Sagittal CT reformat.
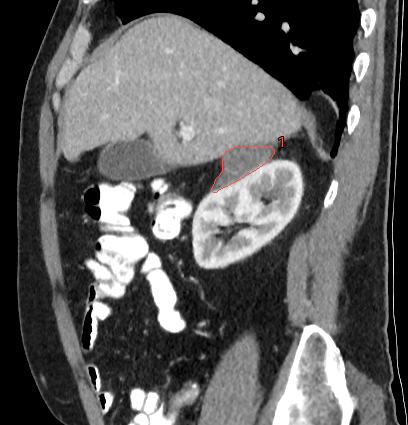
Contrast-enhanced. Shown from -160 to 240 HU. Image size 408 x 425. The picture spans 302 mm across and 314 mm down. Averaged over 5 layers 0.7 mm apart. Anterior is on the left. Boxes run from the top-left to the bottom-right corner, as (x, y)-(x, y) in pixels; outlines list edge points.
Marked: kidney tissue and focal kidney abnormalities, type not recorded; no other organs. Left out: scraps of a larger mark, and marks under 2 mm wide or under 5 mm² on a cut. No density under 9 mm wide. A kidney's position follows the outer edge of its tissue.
Right kidney tissue: outline (278, 160) (295, 162) (302, 174) (302, 198) (300, 201) (300, 205) (292, 220) (278, 236) (249, 257) (221, 269) (205, 270) (200, 268) (197, 265) (193, 254) (192, 225) (197, 208) (201, 201) (210, 192) (217, 191) (223, 186) (241, 178) (258, 166) (267, 162).
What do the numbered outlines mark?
1. Mass next to the right kidney, 53 x 22 mm, probably arising from the adrenal gland; mean about 45 HU, hypodense to the adjacent parenchyma (180 HU).